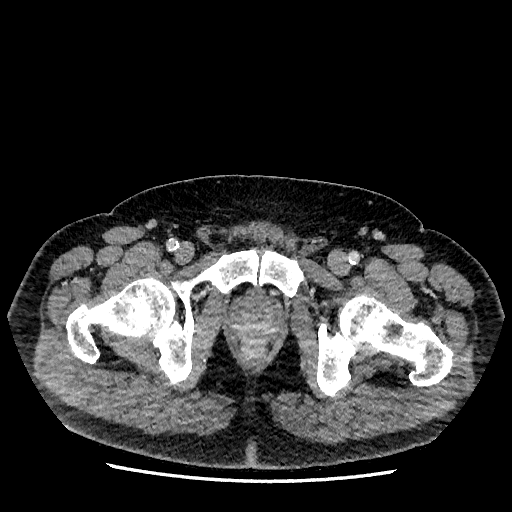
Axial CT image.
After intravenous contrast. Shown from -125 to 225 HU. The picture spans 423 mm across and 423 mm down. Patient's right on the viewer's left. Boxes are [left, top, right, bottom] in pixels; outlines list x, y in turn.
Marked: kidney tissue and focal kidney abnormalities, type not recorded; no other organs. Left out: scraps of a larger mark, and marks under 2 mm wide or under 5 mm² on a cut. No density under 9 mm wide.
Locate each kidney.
No kidney is on this slice, which lies about 16 cm below the level of the kidneys.
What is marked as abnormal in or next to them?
None.